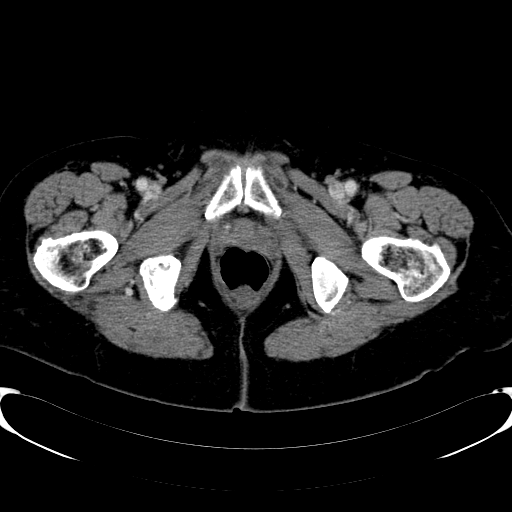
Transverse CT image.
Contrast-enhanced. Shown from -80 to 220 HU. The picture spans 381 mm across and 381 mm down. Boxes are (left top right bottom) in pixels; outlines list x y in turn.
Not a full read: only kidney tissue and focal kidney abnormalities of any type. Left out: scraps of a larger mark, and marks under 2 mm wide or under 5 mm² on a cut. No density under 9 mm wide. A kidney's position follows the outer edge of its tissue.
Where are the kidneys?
This slice is roughly 17 cm below the level of the kidneys and shows no kidney.
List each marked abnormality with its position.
None.